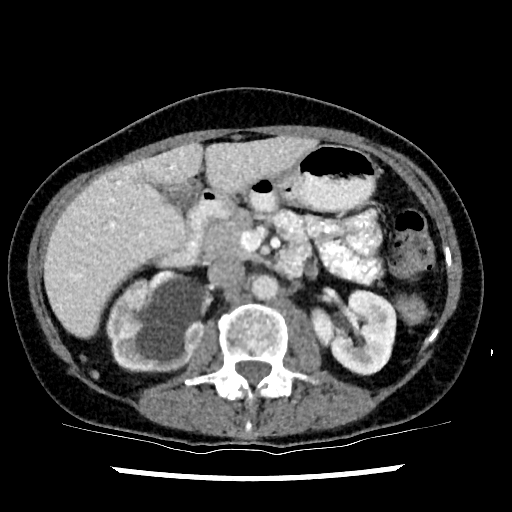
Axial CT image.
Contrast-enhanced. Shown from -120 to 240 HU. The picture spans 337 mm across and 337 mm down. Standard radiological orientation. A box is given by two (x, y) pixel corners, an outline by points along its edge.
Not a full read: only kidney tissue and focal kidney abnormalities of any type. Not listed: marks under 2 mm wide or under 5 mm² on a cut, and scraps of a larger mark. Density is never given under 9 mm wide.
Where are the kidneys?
The right renal parenchyma is at (106, 279)-(206, 374), at the level of its interpolar region. Left kidney (311, 288)-(399, 377), cut through its interpolar region.
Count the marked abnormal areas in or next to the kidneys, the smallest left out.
None.
No abnormality is recorded in either kidney on this cut.